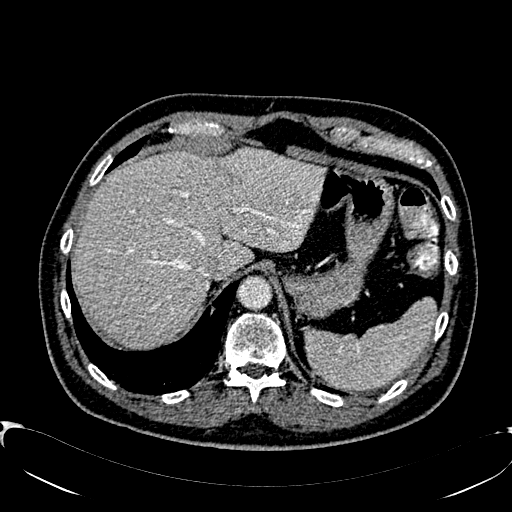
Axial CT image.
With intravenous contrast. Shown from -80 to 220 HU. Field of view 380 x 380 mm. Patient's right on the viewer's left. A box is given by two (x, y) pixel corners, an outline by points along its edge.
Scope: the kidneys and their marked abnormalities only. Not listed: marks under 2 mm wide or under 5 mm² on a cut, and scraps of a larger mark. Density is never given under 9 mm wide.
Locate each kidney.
The slice lies above the level of the kidney, by less than 3 cm; no kidney tissue is cut.
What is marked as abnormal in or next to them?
None.